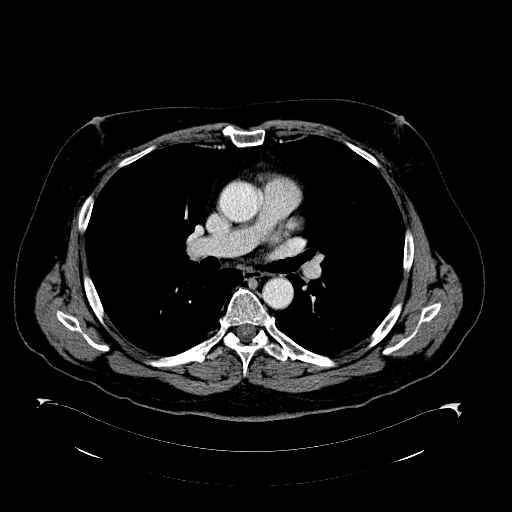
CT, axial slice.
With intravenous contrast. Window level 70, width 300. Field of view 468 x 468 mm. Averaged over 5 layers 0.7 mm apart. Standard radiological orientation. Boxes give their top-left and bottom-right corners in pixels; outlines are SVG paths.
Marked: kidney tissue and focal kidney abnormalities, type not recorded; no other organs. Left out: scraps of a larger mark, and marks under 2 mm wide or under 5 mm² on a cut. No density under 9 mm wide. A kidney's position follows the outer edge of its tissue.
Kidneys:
This slice is about 14 cm above the level of the kidneys and shows no kidney.